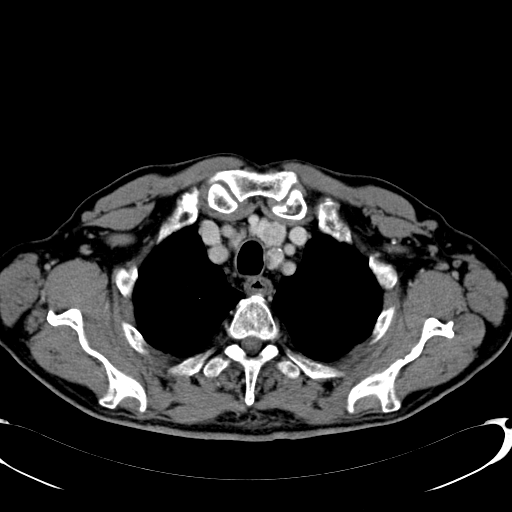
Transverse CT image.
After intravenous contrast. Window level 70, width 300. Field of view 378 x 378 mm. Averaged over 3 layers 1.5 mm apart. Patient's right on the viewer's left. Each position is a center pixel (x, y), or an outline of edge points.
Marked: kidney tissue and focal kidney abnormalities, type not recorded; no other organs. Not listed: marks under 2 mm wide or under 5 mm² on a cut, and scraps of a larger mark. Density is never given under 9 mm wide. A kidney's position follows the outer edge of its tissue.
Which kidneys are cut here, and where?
No kidney is on this slice, which lies roughly 27 cm above the level of the kidneys.
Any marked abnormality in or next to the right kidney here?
No.
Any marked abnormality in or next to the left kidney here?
No.